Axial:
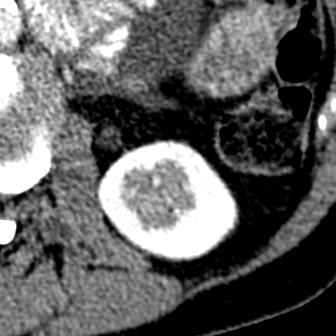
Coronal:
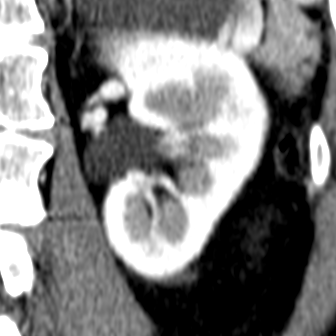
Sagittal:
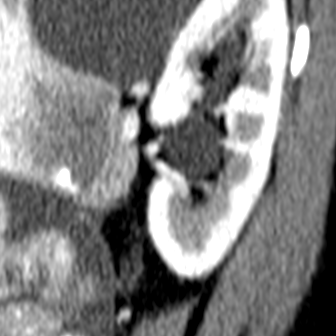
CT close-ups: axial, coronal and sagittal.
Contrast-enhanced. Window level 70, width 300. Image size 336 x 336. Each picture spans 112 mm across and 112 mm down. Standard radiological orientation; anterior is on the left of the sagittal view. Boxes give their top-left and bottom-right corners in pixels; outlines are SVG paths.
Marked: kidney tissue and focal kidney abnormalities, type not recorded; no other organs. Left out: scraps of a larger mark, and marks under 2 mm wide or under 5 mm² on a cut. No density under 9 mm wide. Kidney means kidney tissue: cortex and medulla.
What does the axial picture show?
The left renal parenchyma is at x1=95 y1=138 x2=241 y2=264; the slice crosses its lower pole.
No focal abnormality is marked in the left kidney on this image.
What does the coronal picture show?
The left renal parenchyma is at x1=101 y1=32 x2=271 y2=285.
No abnormality is recorded in the left kidney on this cut.
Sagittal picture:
The left renal parenchyma is at x1=144 y1=0 x2=293 y2=281 (cut off by the picture's edge).
The left kidney shows no marked abnormality here.